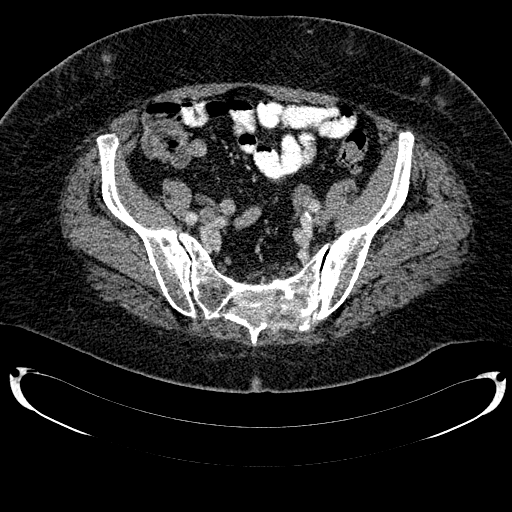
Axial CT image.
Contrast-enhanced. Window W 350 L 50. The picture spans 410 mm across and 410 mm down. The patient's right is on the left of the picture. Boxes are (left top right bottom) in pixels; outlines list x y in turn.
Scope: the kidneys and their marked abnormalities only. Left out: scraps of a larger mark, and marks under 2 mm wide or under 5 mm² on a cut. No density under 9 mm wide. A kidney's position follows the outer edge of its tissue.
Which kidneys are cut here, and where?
No kidney is on this slice, which lies roughly 7 cm below the level of the kidney.
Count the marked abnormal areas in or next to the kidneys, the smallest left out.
None.